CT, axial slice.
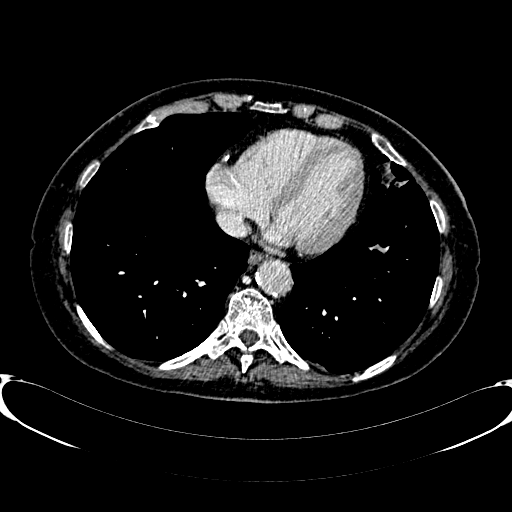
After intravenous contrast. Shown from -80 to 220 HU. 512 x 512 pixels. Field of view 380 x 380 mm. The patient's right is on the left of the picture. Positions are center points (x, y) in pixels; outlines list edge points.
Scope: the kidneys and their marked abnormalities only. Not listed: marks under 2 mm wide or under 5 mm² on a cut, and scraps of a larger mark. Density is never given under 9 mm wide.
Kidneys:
No kidney is on this slice, which lies roughly 11 cm above the level of the kidney.